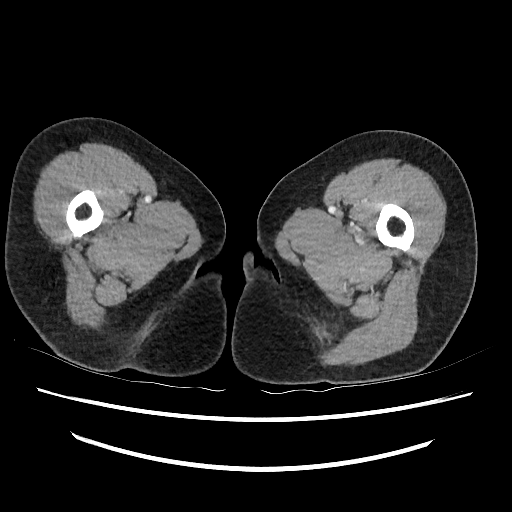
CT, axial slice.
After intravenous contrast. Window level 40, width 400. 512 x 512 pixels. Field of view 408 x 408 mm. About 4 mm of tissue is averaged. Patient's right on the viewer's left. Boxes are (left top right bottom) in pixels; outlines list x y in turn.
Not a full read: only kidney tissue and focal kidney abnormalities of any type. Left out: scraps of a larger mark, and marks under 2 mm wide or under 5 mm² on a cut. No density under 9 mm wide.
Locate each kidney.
This slice is roughly 28 cm below the level of the kidneys and shows no kidney.
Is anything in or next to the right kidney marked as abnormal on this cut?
No.
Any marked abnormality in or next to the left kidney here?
No.